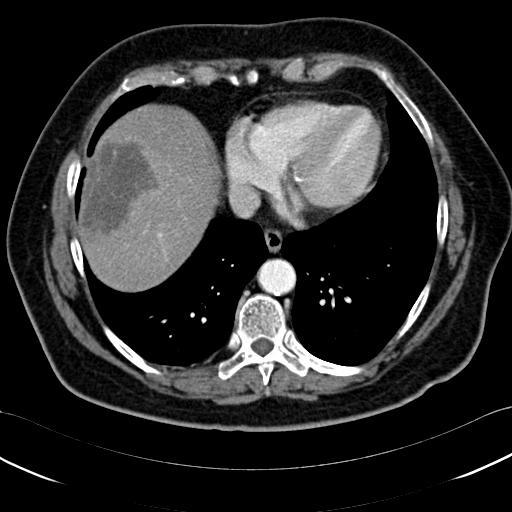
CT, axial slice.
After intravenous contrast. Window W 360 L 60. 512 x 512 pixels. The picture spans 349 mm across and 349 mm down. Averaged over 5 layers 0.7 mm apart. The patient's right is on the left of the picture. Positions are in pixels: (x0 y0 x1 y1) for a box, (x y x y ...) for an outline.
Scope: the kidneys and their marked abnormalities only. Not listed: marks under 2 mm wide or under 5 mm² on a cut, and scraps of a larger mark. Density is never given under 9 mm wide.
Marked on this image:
This slice is roughly 5 cm above the level of the kidneys and shows no kidney.